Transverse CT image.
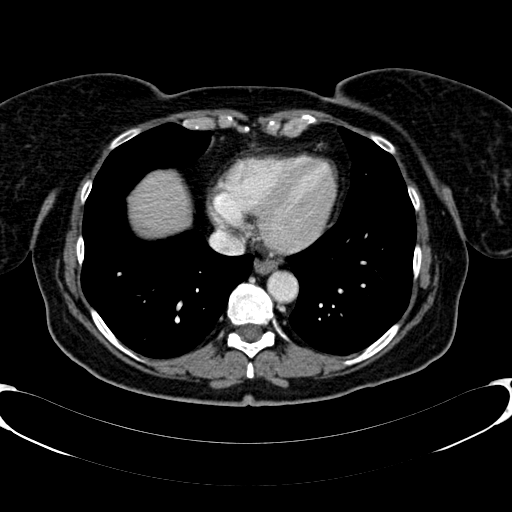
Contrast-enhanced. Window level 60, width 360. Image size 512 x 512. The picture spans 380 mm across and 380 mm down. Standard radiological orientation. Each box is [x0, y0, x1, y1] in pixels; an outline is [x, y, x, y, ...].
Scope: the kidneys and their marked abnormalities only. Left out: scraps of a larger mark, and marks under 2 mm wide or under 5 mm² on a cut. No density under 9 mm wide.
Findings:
No kidney is on this slice, which lies about 8 cm above the level of the kidney.